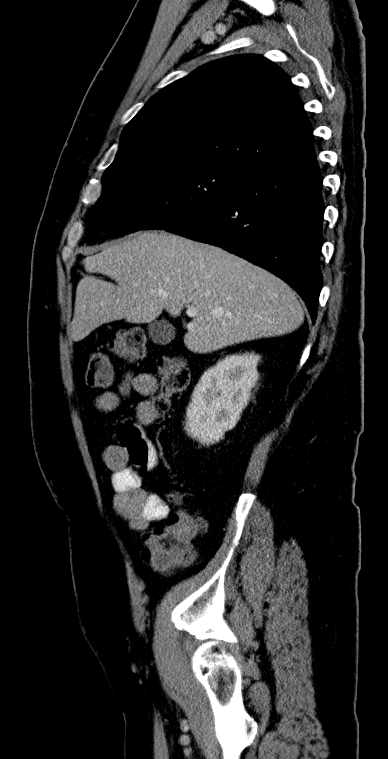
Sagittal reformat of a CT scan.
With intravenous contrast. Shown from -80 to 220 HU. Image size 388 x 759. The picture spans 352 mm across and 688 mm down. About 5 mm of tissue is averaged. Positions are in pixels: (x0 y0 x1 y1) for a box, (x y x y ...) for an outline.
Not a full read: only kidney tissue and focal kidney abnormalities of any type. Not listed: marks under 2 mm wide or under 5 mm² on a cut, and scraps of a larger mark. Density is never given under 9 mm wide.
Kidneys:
Right kidney tissue: outline (247 352 257 354 261 357 258 365 259 375 250 395 247 406 237 421 236 425 217 442 209 444 195 440 187 433 185 428 186 414 195 386 201 376 221 359 236 353).
The right kidney shows no marked lesion here.